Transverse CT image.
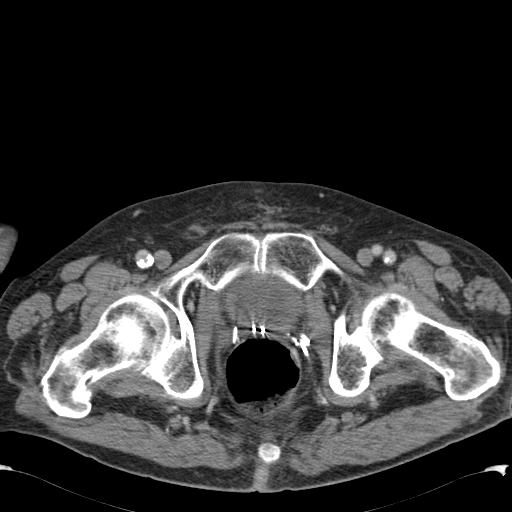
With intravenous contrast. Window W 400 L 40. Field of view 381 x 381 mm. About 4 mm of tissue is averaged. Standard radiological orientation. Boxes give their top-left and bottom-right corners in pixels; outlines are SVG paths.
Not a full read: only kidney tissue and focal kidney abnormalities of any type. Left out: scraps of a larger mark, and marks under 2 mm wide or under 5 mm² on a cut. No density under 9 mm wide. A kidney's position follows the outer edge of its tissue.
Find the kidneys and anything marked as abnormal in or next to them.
The slice lies below the level of the kidneys, by about 20 cm; no kidney tissue is cut.